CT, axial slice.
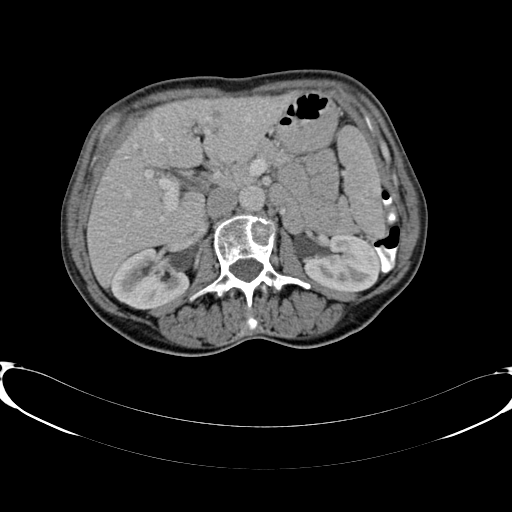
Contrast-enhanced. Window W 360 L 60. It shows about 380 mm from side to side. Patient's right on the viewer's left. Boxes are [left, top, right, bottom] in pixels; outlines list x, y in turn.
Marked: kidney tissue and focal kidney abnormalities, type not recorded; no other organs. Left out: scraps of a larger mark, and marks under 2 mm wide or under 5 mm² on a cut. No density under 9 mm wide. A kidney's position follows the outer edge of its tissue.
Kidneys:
Right kidney [110, 247, 192, 311], cut through its middle third. Left kidney [303, 232, 383, 295]; the slice crosses its middle third.
No focal lesion is recorded in the left kidney on this cut.